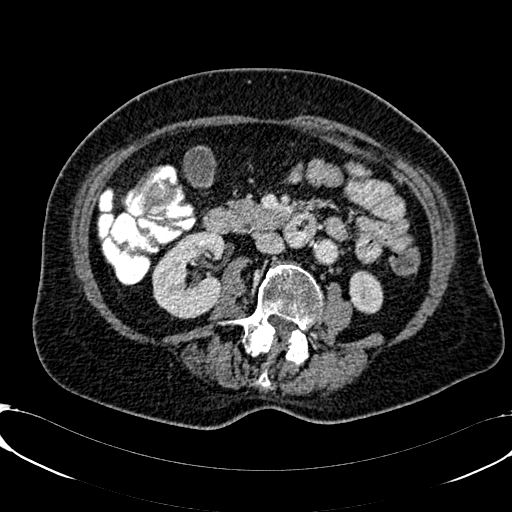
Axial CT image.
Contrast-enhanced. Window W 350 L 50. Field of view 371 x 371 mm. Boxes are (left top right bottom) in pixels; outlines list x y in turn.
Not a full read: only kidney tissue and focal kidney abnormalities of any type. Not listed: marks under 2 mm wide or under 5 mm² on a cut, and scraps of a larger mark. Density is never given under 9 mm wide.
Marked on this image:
Right kidney tissue: (150 230 226 320), cut through its interpolar region. Left kidney (347 269 385 316), at the level of its lower pole.
No focal lesion is recorded in either kidney on this cut.